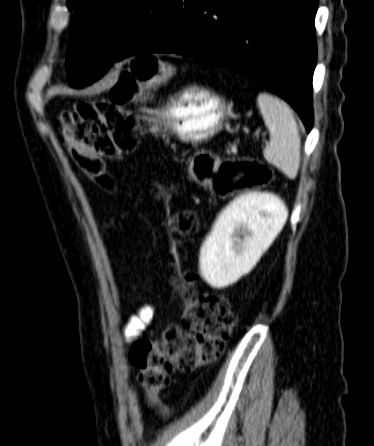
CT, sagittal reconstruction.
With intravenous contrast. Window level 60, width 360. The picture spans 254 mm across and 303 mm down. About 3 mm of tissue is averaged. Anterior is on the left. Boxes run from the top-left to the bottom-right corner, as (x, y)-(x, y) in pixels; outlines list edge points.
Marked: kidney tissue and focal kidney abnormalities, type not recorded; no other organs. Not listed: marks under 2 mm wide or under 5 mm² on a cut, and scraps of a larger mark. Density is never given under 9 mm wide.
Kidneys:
Left kidney tissue: outline (248, 192) (271, 192) (277, 195) (283, 201) (287, 208) (287, 220) (273, 243) (249, 272) (236, 280) (228, 287) (218, 288) (211, 286) (199, 271) (201, 264) (201, 250) (204, 241) (212, 230) (215, 221) (223, 208) (231, 200) (243, 193).
No focal abnormality is marked in the left kidney on this image.